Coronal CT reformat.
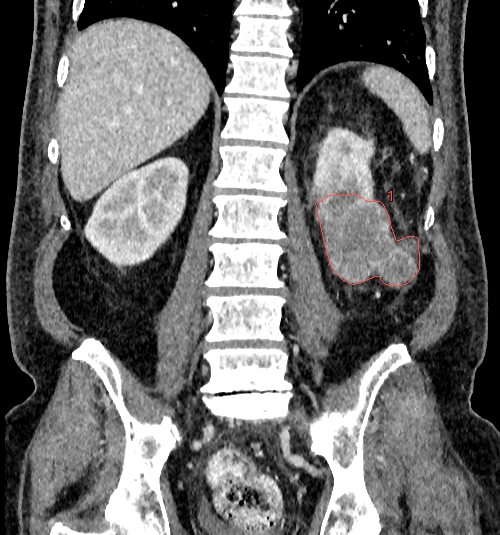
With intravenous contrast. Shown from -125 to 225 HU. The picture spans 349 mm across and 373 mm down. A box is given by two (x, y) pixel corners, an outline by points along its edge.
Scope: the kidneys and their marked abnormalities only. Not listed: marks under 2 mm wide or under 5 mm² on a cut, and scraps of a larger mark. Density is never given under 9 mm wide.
Right kidney (83, 152)-(190, 270). Left kidney tissue: outline (335, 128) (351, 131) (361, 139) (374, 140) (374, 158) (371, 164) (371, 171) (375, 187) (371, 190) (371, 191) (378, 199) (378, 203) (366, 203) (362, 199) (359, 199) (357, 197) (330, 197) (326, 199) (323, 203) (316, 202) (314, 178) (317, 165) (318, 150) (323, 138) (328, 131).
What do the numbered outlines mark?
1. Lesion of the left kidney, 84 x 58 mm, attenuation near 70 HU.